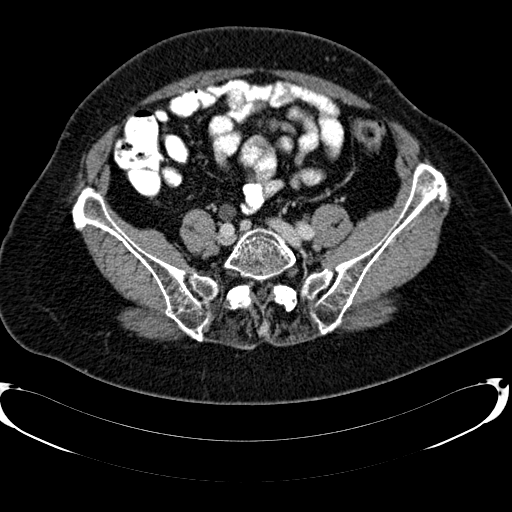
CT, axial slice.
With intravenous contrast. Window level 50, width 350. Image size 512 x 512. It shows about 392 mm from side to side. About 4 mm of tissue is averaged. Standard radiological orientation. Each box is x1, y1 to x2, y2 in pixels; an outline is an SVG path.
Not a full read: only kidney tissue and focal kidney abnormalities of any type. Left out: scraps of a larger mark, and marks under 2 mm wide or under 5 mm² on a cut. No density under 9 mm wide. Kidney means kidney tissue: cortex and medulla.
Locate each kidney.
The slice lies below the level of the kidneys, by roughly 6 cm; no kidney tissue is cut.
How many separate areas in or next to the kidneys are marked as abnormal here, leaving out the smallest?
None.